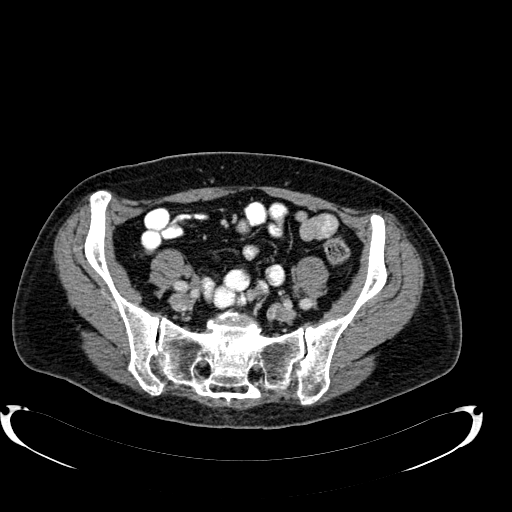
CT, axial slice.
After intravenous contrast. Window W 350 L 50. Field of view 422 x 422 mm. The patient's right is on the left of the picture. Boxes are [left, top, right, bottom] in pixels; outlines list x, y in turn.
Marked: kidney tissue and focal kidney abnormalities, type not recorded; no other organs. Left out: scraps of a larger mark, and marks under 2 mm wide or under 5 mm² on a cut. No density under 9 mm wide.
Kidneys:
This slice is about 9 cm below the level of the kidneys and shows no kidney.